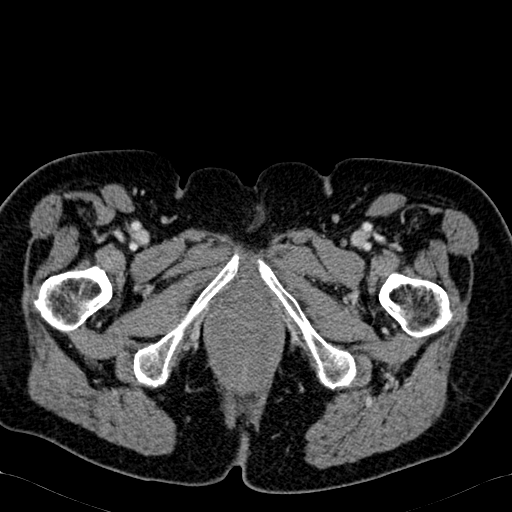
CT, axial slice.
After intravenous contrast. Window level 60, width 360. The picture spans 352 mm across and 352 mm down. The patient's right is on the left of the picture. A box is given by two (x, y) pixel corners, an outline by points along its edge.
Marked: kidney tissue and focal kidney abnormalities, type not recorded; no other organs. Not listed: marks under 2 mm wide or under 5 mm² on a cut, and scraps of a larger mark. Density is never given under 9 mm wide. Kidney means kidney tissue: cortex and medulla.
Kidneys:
The slice lies below the level of the kidney, by about 21 cm; no kidney tissue is cut.